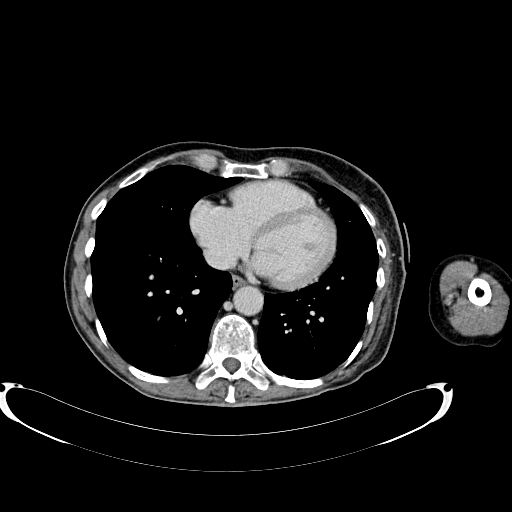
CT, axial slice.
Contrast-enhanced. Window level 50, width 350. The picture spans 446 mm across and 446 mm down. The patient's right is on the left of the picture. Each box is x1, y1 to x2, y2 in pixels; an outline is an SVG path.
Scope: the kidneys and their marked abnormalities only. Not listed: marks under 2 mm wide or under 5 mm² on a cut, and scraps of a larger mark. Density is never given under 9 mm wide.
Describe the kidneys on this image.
No kidney is on this slice, which lies about 9 cm above the level of the kidneys.